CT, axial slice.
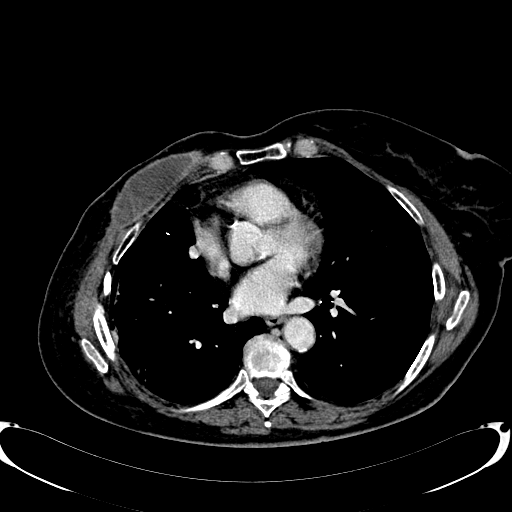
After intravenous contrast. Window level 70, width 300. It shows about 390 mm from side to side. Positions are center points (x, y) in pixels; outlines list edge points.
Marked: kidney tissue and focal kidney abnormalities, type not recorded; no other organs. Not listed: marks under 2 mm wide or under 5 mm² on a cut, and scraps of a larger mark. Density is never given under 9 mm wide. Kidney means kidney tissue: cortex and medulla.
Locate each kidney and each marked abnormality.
The slice lies above the level of the kidney, by roughly 12 cm; no kidney tissue is cut.